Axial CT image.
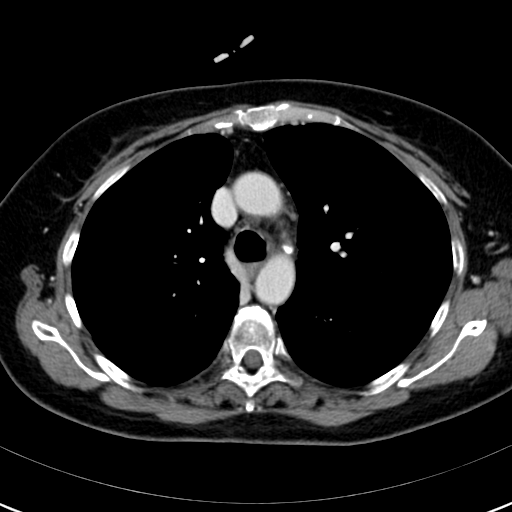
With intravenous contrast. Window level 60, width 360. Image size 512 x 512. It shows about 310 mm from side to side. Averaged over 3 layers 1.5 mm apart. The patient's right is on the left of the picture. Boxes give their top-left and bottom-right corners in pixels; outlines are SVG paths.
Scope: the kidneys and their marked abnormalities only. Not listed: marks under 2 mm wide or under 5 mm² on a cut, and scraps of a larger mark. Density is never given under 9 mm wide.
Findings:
The slice lies above the level of the kidneys, by about 16 cm; no kidney tissue is cut.